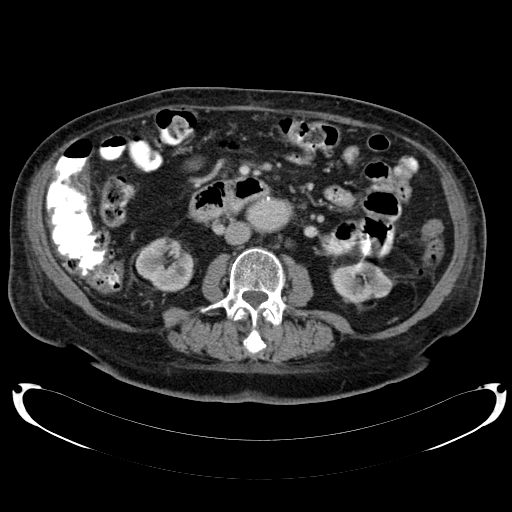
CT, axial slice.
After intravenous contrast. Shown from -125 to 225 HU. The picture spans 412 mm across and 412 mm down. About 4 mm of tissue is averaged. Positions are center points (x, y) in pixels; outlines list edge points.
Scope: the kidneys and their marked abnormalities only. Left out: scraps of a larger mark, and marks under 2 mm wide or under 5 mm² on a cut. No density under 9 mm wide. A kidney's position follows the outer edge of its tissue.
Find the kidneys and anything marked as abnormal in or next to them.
Right kidney tissue: outline (164, 238) (167, 244) (171, 244) (171, 240) (178, 241) (181, 249) (186, 252) (193, 260) (193, 275) (191, 276) (188, 285) (183, 290) (159, 290) (151, 281) (147, 280) (137, 272) (136, 261) (140, 251) (144, 247) (151, 244) (153, 241); the slice crosses its lower pole. Left kidney tissue: outline (363, 261) (366, 263) (363, 269) (365, 272) (369, 274) (374, 270) (374, 267) (380, 268) (384, 274) (393, 282) (393, 287) (391, 288) (388, 295) (385, 297) (376, 298) (375, 294) (372, 293) (367, 301) (362, 303) (349, 302) (339, 295) (337, 292) (336, 288) (333, 285) (332, 273) (338, 268) (356, 265) (357, 263); the slice crosses its lower pole.
| Finding | Site and notes | Size | Density | Location |
|---|---|---|---|---|
| focal abnormality, right kidney | anterior part | 7 by 5 mm | - | center (168, 240) |
| focal abnormality, right kidney | medial part | 8 by 6 mm | - | center (180, 271) |
| focal abnormality, left kidney | anterolateral part | 9 by 8 mm | - | center (368, 268) |
| focal abnormality, left kidney | posterolateral part | 6 by 5 mm | - | center (372, 296) |